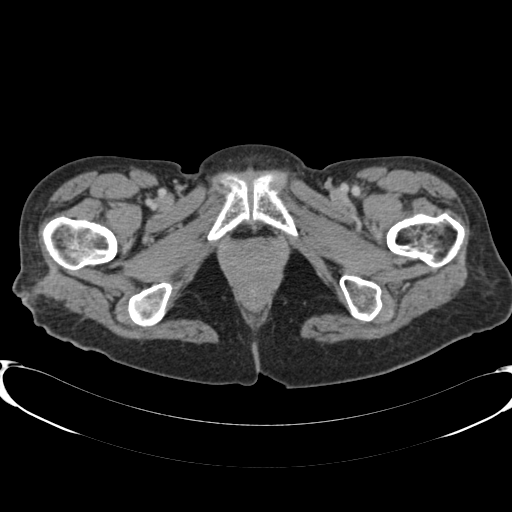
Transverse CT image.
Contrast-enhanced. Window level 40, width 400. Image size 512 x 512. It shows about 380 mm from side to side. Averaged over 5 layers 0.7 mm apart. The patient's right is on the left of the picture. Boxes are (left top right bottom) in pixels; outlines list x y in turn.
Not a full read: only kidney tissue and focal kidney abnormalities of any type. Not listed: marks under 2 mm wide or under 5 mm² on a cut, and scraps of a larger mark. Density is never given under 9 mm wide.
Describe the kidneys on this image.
This slice is about 19 cm below the level of the kidneys and shows no kidney.